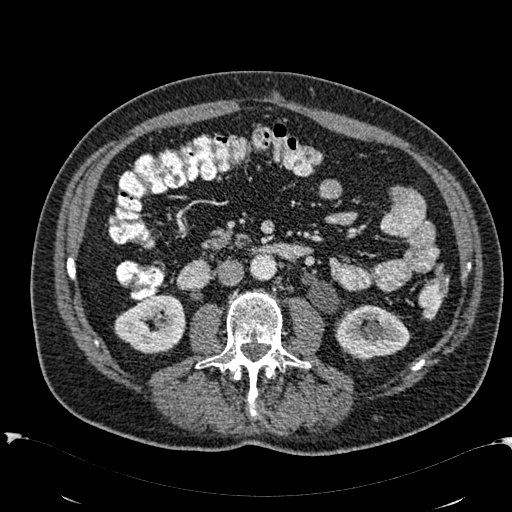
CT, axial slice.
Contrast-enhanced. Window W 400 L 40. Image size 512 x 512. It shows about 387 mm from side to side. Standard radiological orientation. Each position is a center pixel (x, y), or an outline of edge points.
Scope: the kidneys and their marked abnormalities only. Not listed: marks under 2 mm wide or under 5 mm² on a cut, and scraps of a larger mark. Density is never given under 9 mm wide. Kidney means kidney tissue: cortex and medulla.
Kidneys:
Right kidney tissue: outline (159, 294) (175, 297) (183, 306) (186, 317) (185, 331) (179, 342) (174, 347) (168, 350) (152, 353) (138, 352) (127, 341) (125, 341) (116, 334) (115, 321) (121, 314) (126, 312) (127, 310); the slice crosses its lower pole. Left kidney tissue: outline (363, 306) (379, 307) (398, 318) (404, 324) (410, 334) (409, 342) (401, 350) (391, 355) (378, 356) (374, 358) (360, 358) (346, 352) (341, 347) (337, 339) (337, 329) (340, 323) (350, 312), at the level of its lower pole.
No abnormality is recorded in either kidney on this cut.